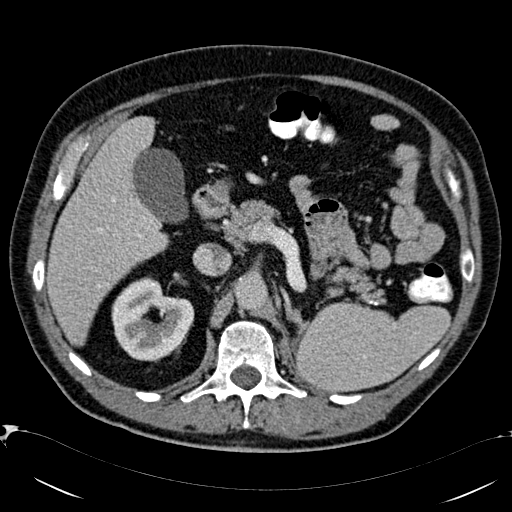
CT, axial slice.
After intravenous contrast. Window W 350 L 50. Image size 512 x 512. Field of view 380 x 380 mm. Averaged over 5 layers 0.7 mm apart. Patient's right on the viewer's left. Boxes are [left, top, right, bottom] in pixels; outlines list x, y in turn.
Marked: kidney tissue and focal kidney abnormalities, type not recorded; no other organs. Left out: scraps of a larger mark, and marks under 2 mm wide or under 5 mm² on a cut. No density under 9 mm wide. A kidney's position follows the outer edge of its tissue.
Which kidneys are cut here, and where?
Right kidney [110, 277, 196, 362]. There is no left kidney.
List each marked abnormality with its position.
No focal abnormality is recorded in the right kidney on this cut.